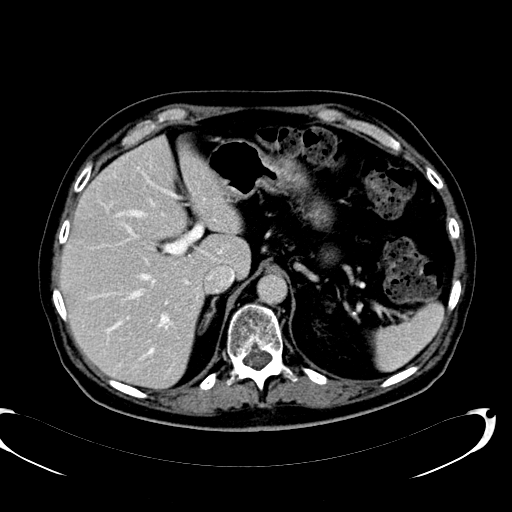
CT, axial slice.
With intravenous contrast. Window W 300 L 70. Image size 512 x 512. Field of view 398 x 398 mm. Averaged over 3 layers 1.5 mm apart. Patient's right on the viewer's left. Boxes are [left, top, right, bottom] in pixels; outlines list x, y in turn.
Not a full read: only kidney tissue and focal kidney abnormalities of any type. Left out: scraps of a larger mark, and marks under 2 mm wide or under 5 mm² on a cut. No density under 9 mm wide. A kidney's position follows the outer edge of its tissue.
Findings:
No kidney is on this slice, which lies less than 3 cm above the level of the kidneys.